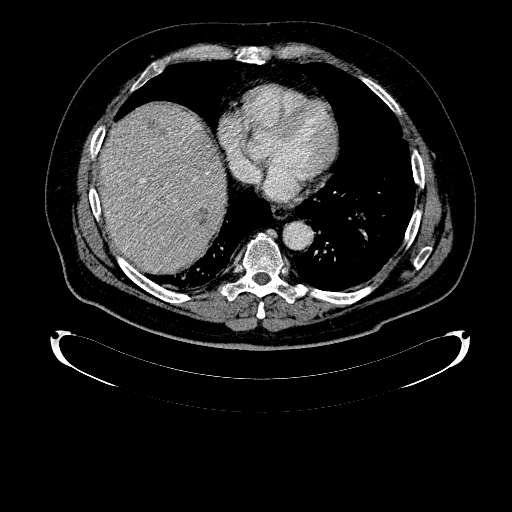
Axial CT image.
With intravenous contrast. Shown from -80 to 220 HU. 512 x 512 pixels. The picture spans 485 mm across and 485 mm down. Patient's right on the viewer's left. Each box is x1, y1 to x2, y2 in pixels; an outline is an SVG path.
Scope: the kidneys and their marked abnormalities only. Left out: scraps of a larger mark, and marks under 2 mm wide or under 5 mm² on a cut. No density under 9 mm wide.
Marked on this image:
This slice is about 9 cm above the level of the kidneys and shows no kidney.